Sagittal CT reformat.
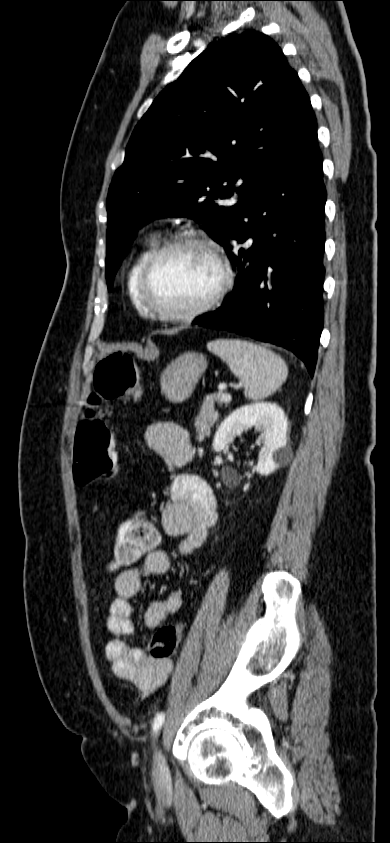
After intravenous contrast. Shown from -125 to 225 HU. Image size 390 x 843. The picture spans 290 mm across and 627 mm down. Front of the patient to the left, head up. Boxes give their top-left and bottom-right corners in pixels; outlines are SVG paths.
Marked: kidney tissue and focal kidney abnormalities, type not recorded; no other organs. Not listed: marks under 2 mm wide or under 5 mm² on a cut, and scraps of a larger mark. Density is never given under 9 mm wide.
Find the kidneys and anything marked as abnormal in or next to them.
Left kidney tissue: outline M261 401H270L276 405H279L284 411L290 425V442L292 445V448H289L285 444L273 453V460L277 464V468L275 472H272L267 476L261 474L256 469L258 454L260 452L264 439L261 433L256 429H248L244 433H242L232 445L224 450L217 451L214 449V437L221 423L235 409H239L245 405H253Z.
The left kidney has an abnormality of 20 x 16 mm, posterior part, outline M286 444L289 447L292 448V450L294 452L293 454L294 457L292 459L291 463L288 466H284L279 470L276 469L277 465L273 461L272 454L275 450Z; about 15 HU inside, near water density, lower than the kidney tissue beside it (about 155 HU).